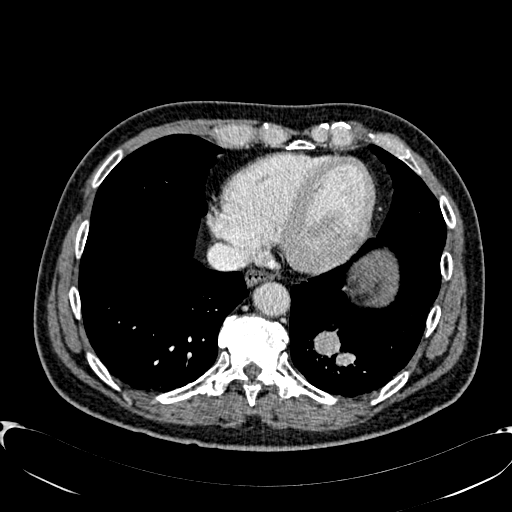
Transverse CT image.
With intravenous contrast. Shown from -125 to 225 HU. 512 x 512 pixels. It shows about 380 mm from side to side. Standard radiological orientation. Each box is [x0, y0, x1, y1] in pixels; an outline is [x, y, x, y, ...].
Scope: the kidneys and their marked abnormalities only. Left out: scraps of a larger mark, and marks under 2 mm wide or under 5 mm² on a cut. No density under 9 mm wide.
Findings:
This slice is about 6 cm above the level of the kidney and shows no kidney.